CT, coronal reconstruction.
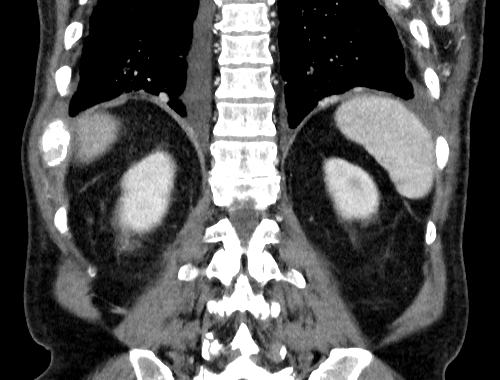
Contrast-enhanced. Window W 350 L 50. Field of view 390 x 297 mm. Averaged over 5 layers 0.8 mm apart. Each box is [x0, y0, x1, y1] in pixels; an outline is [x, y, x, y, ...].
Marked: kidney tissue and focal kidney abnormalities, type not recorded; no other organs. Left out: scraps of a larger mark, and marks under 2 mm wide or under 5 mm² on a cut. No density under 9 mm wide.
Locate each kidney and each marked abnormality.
The right renal parenchyma is at [117, 150, 176, 235]. The left renal parenchyma is at [323, 156, 381, 221].
No focal abnormality is marked in either kidney on this image.